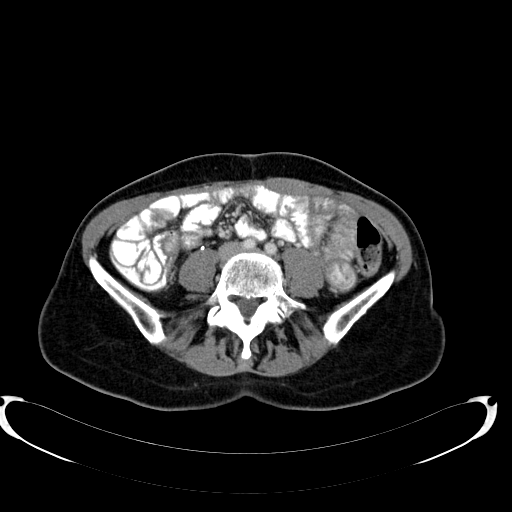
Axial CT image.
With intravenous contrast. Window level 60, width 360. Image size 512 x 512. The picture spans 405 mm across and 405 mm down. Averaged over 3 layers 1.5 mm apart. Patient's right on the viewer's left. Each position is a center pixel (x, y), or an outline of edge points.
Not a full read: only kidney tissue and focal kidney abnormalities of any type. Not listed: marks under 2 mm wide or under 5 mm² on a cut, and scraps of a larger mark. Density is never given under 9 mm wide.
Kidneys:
This slice is about 4 cm below the level of the kidney and shows no kidney.